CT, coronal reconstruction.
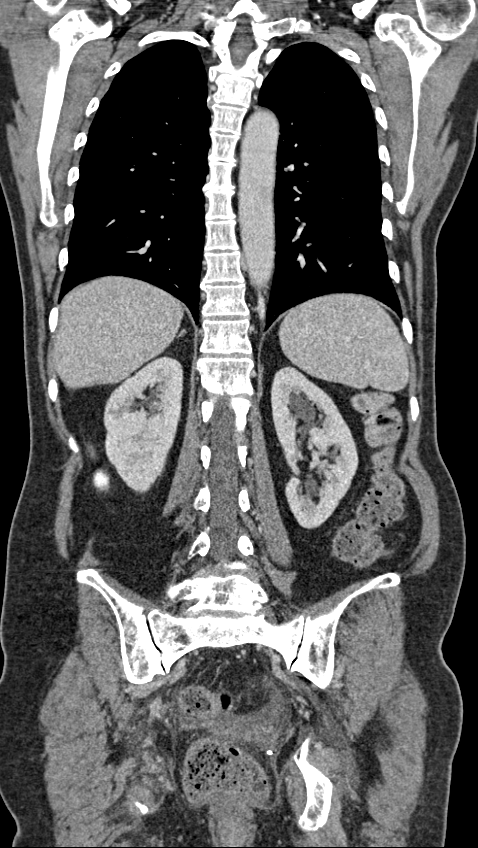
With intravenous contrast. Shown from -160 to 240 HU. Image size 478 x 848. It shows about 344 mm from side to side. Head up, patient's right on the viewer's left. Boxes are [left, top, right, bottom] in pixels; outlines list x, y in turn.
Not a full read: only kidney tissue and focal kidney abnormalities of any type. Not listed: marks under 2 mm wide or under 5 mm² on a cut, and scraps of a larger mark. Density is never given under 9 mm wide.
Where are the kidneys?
Right kidney tissue: outline [161, 357, 174, 358, 182, 365, 183, 368, 183, 384, 180, 398, 179, 421, 175, 431, 173, 446, 168, 453, 164, 469, 146, 492, 138, 493, 132, 490, 126, 484, 106, 454, 106, 403, 110, 395, 121, 383, 134, 375, 145, 365]. Left kidney tissue: outline [284, 367, 293, 367, 298, 370, 312, 383, 314, 383, 324, 391, 334, 401, 349, 428, 357, 448, 357, 467, 349, 490, 341, 499, 334, 513, 323, 524, 316, 528, 304, 528, 295, 519, 286, 499, 287, 484, 290, 478, 299, 478, 299, 490, 302, 493, 311, 496, 315, 501, 316, 501, 319, 498, 322, 488, 322, 479, 320, 477, 319, 469, 323, 465, 331, 464, 339, 454, 334, 446, 330, 445, 324, 452, 321, 452, 311, 441, 311, 434, 318, 431, 323, 426, 326, 419, 326, 416, 323, 411, 312, 400, 301, 392, 297, 391, 290, 398, 291, 403, 289, 409, 290, 413, 296, 418, 298, 424, 296, 428, 296, 442, 299, 452, 297, 454, 298, 460, 296, 463, 296, 466, 299, 468, 299, 472, 295, 474, 288, 466, 284, 459, 284, 454, 279, 443, 278, 437, 276, 435, 274, 413, 271, 403, 271, 389, 275, 374].
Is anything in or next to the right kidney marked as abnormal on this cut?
None to list on this cut.
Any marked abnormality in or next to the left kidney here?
None to list on this cut.